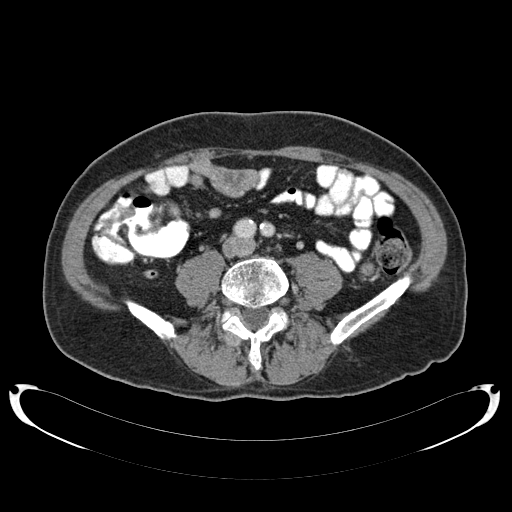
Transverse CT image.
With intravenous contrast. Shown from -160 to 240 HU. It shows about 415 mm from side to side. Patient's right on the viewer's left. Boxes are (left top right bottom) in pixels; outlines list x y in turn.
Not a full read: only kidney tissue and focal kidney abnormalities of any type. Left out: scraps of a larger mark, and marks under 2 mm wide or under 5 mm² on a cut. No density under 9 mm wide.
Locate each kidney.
This slice is roughly 3 cm below the level of the kidneys and shows no kidney.
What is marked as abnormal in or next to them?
None.